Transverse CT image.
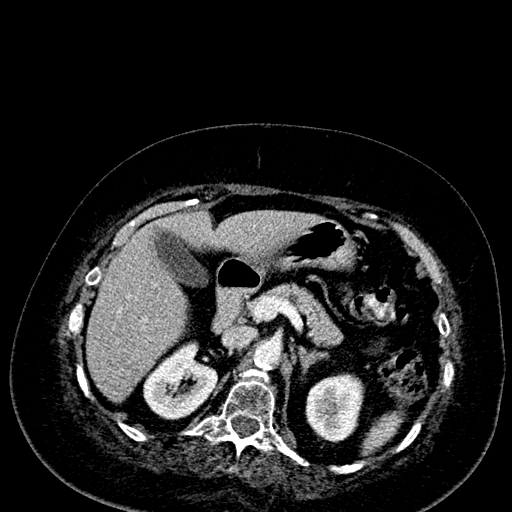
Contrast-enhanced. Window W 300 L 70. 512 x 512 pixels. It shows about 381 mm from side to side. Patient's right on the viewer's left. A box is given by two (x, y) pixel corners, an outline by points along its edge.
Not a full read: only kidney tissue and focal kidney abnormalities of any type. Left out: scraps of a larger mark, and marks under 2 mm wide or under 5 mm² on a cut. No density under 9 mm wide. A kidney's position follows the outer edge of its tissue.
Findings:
Right kidney tissue: outline (189, 345) (194, 345) (196, 348) (194, 357) (196, 362) (215, 371) (218, 376) (217, 383) (214, 391) (194, 413) (186, 415) (183, 418) (165, 418) (162, 415) (157, 414) (154, 410) (152, 410) (152, 408) (146, 402) (146, 382) (151, 377) (153, 372) (165, 360) (175, 355) (180, 349) (188, 347); the slice crosses its upper pole. Left kidney tissue: outline (337, 376) (351, 376) (352, 378) (356, 379) (360, 384) (361, 400) (359, 411) (357, 412) (356, 425) (351, 433) (347, 437) (340, 439) (339, 441) (328, 441) (327, 439) (317, 434) (309, 425) (308, 419) (306, 417) (307, 395) (309, 395) (309, 392) (312, 390) (312, 388) (315, 387) (318, 383) (323, 382) (327, 379) (336, 378); the slice crosses its upper pole.
No abnormality is recorded in either kidney on this cut.